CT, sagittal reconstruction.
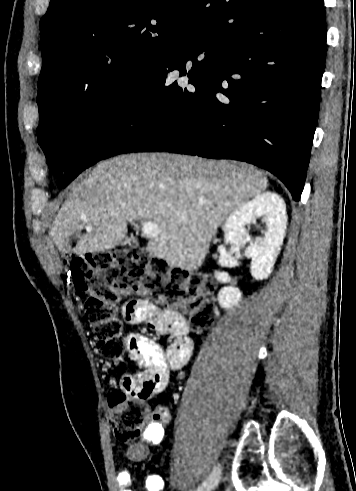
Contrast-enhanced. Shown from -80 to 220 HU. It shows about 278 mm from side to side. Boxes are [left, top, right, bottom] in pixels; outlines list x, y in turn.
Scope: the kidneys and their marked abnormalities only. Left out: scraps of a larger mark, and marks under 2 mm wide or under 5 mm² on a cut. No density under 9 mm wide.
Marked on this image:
Right kidney tissue: in two parts, outline [223, 287, 237, 287, 241, 292, 239, 298, 236, 300, 235, 304, 233, 306, 222, 306, 219, 303, 219, 292, 222, 290] and outline [260, 193, 277, 194, 285, 203, 287, 214, 287, 226, 285, 229, 285, 235, 280, 245, 275, 264, 270, 275, 264, 279, 258, 279, 253, 276, 251, 270, 252, 260, 249, 258, 247, 251, 258, 244, 263, 238, 263, 230, 265, 227, 265, 223, 263, 219, 258, 218, 247, 227, 246, 228, 248, 232, 239, 240, 238, 250, 230, 249, 230, 245, 222, 229, 236, 209].
No focal abnormality is marked in the right kidney on this image.